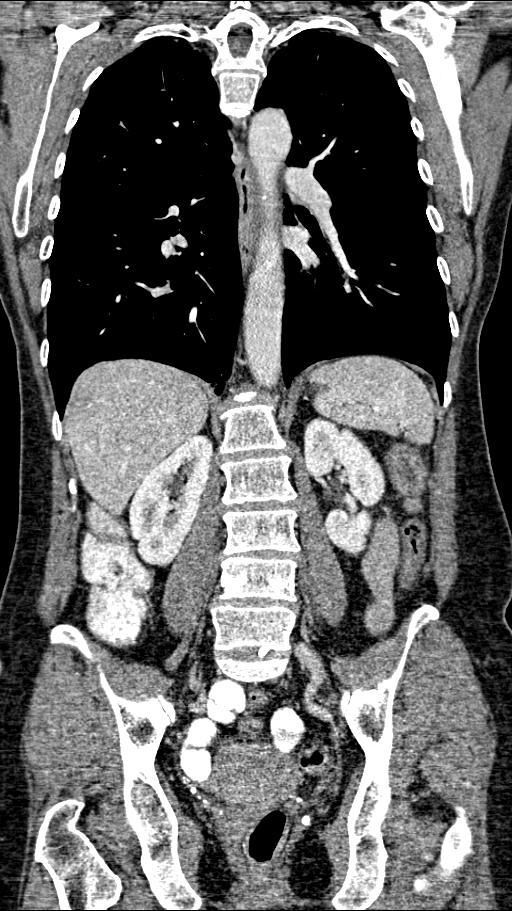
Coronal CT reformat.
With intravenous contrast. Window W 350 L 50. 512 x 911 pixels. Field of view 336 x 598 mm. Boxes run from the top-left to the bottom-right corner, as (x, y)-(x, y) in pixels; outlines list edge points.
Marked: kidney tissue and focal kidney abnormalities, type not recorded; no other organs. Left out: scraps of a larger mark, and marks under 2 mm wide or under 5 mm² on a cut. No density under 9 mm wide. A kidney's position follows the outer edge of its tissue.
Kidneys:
Right kidney tissue: (128, 432)-(214, 567). Left kidney tissue: in two parts, outline (316, 419) (322, 419) (331, 423) (341, 434) (344, 429) (349, 430) (358, 441) (368, 449) (369, 453) (377, 461) (383, 475) (384, 488) (380, 497) (373, 505) (363, 507) (353, 495) (350, 487) (351, 484) (341, 461) (339, 461) (333, 466) (331, 470) (321, 476) (312, 473) (307, 469) (304, 454) (306, 429) (307, 424) and outline (334, 510) (341, 510) (349, 513) (356, 513) (361, 510) (365, 510) (371, 516) (370, 528) (367, 531) (365, 540) (360, 548) (354, 553) (341, 549) (330, 538) (328, 528) (325, 524) (329, 513).
No focal abnormality is recorded in either kidney on this cut.